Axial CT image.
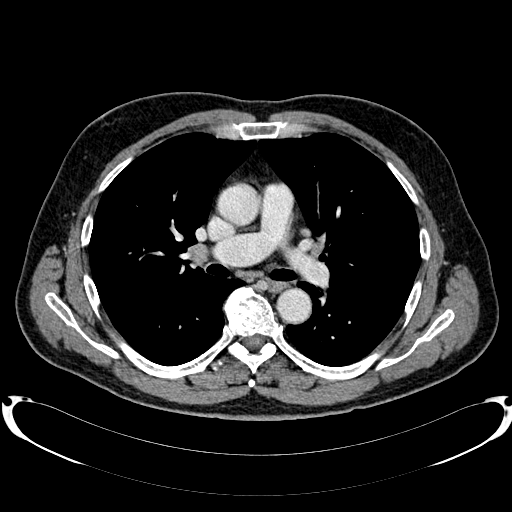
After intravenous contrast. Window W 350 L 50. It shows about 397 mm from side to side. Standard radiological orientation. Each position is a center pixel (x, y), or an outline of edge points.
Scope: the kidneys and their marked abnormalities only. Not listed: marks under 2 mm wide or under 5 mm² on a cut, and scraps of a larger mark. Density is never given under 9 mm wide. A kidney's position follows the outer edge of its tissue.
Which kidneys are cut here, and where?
This slice is roughly 16 cm above the level of the kidneys and shows no kidney.
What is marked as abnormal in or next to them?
None.